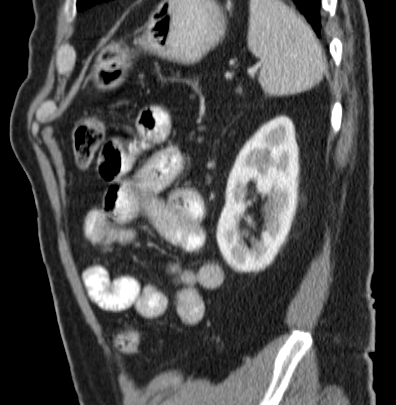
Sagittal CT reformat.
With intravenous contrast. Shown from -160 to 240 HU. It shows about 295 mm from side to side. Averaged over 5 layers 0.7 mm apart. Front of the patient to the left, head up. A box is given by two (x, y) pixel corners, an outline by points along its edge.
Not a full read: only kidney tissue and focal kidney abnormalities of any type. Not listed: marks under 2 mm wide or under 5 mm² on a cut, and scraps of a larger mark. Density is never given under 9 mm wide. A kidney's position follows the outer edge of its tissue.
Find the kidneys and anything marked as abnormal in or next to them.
Left kidney tissue: outline (279, 116) (285, 116) (290, 119) (293, 123) (295, 137) (298, 145) (299, 179) (297, 209) (295, 211) (294, 218) (291, 223) (287, 238) (280, 247) (278, 253) (270, 265) (261, 270) (257, 274) (243, 274) (233, 270) (225, 262) (216, 240) (216, 230) (225, 204) (225, 192) (227, 190) (228, 179) (231, 174) (232, 168) (235, 164) (237, 156) (248, 140) (264, 124).